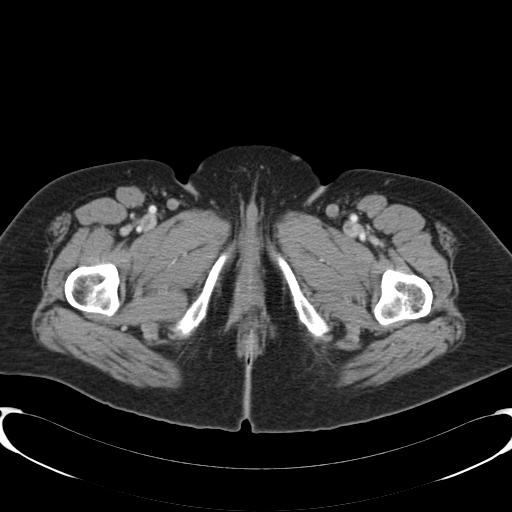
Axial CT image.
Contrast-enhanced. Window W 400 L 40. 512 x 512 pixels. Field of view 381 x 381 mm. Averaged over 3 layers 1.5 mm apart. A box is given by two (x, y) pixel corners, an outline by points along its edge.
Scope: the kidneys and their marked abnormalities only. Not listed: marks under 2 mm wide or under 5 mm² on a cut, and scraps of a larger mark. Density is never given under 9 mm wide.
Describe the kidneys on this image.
The slice lies below the level of the kidneys, by roughly 22 cm; no kidney tissue is cut.